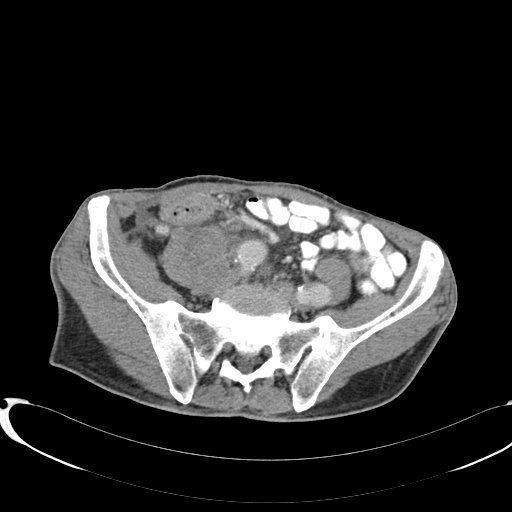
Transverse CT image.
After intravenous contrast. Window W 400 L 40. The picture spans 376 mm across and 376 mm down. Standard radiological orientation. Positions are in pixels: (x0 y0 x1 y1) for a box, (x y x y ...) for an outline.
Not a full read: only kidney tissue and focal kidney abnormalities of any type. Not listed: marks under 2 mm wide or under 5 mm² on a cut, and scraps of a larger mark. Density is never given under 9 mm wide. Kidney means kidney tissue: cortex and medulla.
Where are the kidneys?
This slice is about 9 cm below the level of the kidneys and shows no kidney.
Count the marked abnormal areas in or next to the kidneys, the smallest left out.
None.